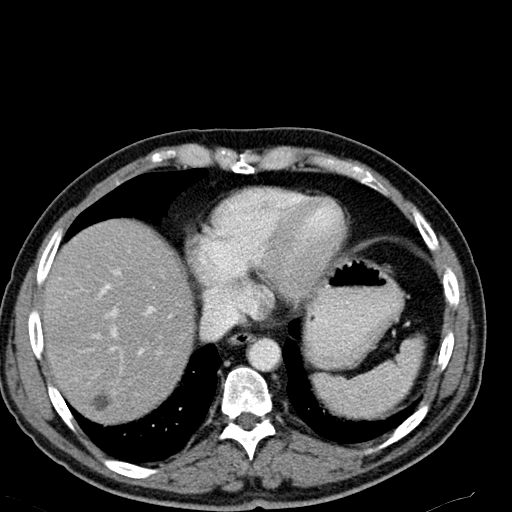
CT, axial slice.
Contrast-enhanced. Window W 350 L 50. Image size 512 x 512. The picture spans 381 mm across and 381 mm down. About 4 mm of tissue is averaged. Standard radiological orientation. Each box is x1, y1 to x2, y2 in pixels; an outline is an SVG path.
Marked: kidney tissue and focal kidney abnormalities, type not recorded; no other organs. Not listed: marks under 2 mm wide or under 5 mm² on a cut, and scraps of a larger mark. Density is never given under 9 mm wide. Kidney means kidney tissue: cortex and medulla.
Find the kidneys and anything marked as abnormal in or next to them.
No kidney is on this slice, which lies about 7 cm above the level of the kidneys.